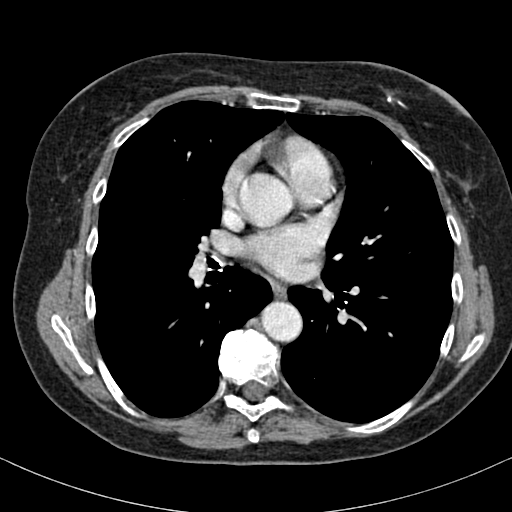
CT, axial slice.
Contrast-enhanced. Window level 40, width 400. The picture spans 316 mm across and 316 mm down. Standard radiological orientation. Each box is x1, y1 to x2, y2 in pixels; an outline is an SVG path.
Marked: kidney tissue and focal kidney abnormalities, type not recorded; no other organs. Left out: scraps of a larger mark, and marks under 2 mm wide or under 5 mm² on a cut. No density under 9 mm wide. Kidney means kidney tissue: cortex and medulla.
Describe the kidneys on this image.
This slice is roughly 6 cm above the level of the kidneys and shows no kidney.